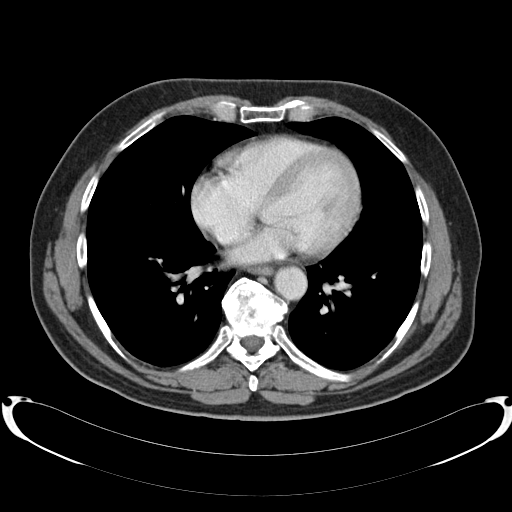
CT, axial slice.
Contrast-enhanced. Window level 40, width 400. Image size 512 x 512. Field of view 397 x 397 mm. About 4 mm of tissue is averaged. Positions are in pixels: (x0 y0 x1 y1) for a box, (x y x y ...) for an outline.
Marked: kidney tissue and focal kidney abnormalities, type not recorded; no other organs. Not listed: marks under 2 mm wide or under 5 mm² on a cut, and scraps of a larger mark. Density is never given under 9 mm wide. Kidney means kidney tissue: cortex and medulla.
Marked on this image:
No kidney is on this slice, which lies about 11 cm above the level of the kidneys.